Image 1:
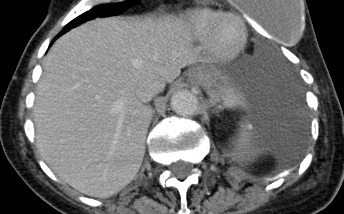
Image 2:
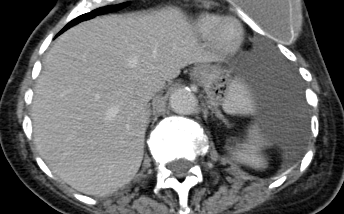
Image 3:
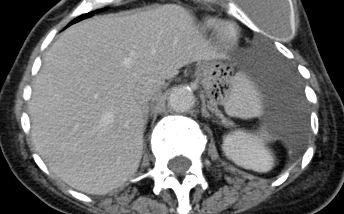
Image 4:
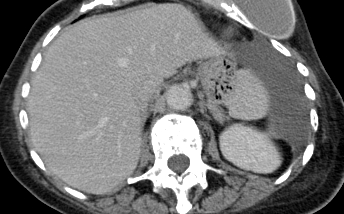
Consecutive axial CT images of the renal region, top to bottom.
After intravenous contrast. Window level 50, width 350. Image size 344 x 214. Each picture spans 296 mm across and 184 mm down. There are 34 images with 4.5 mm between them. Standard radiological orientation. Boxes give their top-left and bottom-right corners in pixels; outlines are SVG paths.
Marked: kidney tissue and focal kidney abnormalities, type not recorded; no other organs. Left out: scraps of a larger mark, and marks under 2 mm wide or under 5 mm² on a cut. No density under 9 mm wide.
The left kidney comes into view on image 2. On image 2, left kidney x1=233 y1=147 x2=269 y2=171. Lesion of the left kidney, anteromedial upper pole, 0.7 x 0.6 cm, seen on image 2, x1=227 y1=139 x2=237 y2=149.
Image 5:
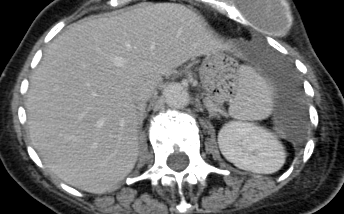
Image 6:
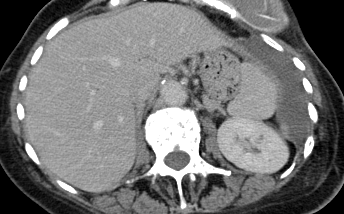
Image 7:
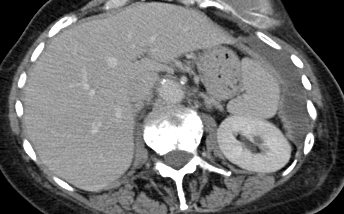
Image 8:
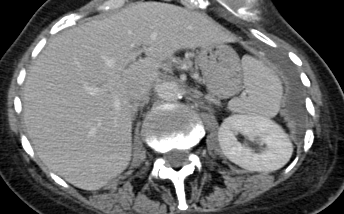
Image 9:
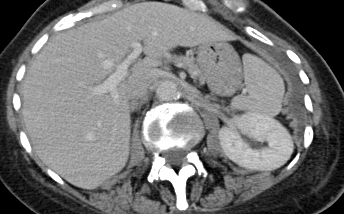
Image 7: left kidney x1=215 y1=113 x2=294 y2=175. The left kidney has a lesion of 1.0 x 0.8 cm, at the junction of the interpolar region and upper pole, seen from image 6 to 8; on image 7 it is at x1=252 y1=134 x2=265 y2=146.
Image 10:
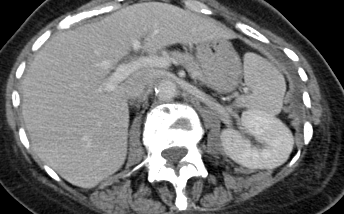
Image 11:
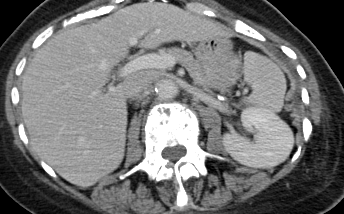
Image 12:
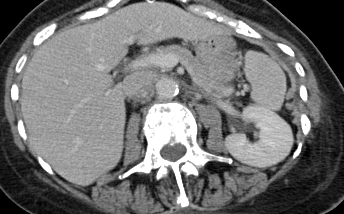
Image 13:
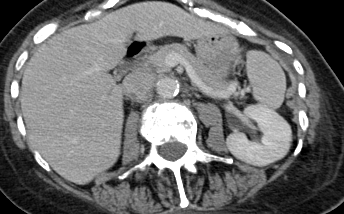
Image 12: left kidney x1=223 y1=104 x2=296 y2=169. Images 10 to 13: no lesion recorded.
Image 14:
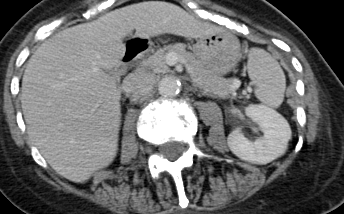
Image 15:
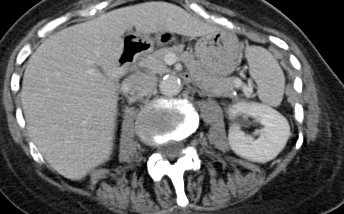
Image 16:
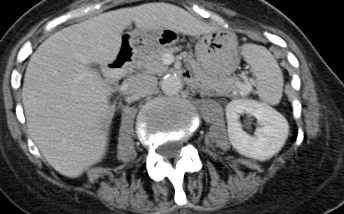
On image 16, left kidney x1=224 y1=96 x2=291 y2=163.
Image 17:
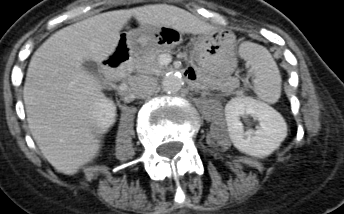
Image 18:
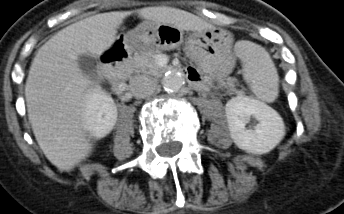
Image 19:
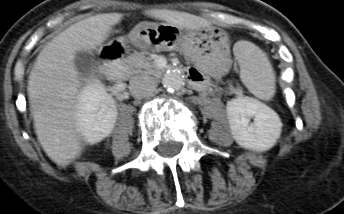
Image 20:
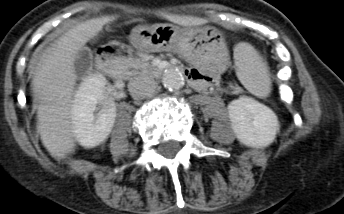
The right kidney comes into view on image 17. Image 17: right kidney x1=90 y1=96 x2=118 y2=135 and left kidney x1=223 y1=95 x2=289 y2=160. Left renal lesion, on image 17 at x1=242 y1=134 x2=248 y2=141; smaller than 5 mm in this plane.
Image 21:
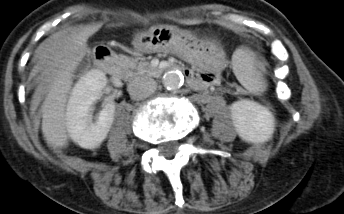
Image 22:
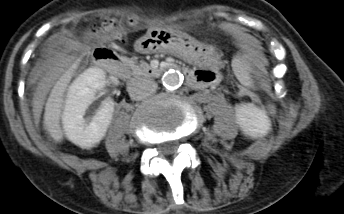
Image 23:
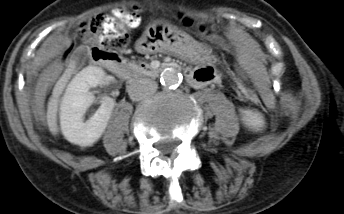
On image 22, right kidney x1=60 y1=66 x2=116 y2=150 and left kidney x1=233 y1=101 x2=273 y2=140. Images 21 to 23: no lesion recorded. The left kidney ends on image 23.
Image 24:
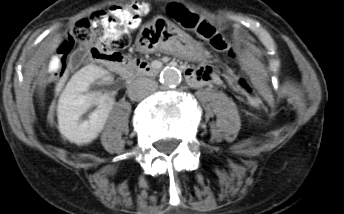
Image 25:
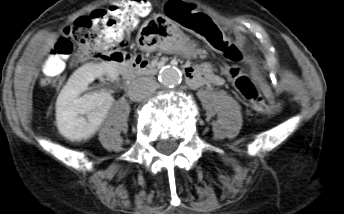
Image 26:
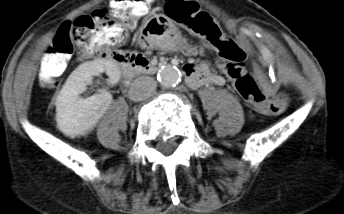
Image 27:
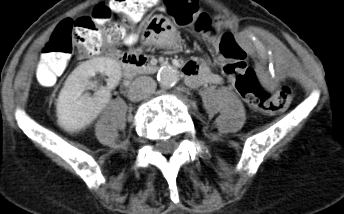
On image 24, right kidney x1=56 y1=63 x2=115 y2=146. No lesion is marked on images 24 to 27.
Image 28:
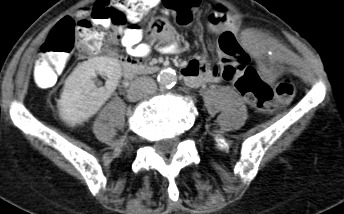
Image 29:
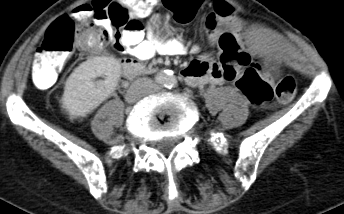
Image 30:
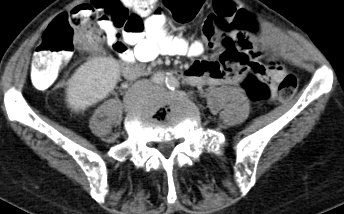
On image 28, right kidney x1=56 y1=55 x2=124 y2=128. No lesion is marked on images 28 to 30.
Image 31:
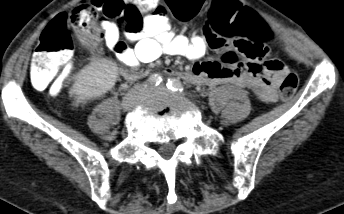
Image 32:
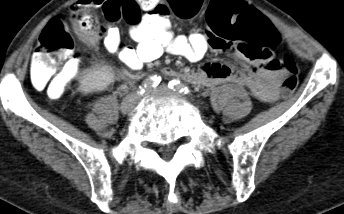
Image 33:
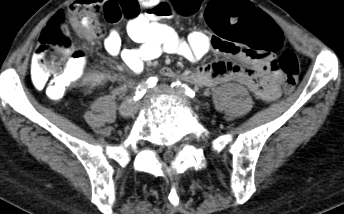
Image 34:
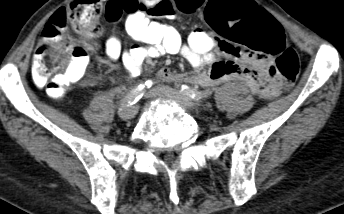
On image 32, right kidney x1=77 y1=65 x2=117 y2=95. Images 31 to 34: no lesion recorded. The right kidney ends on image 33.
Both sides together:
Right kidney: about 120 mL of kidney tissue.
Left kidney: about 10.5 cm long, about 170 mL of kidney tissue, three marked lesions.